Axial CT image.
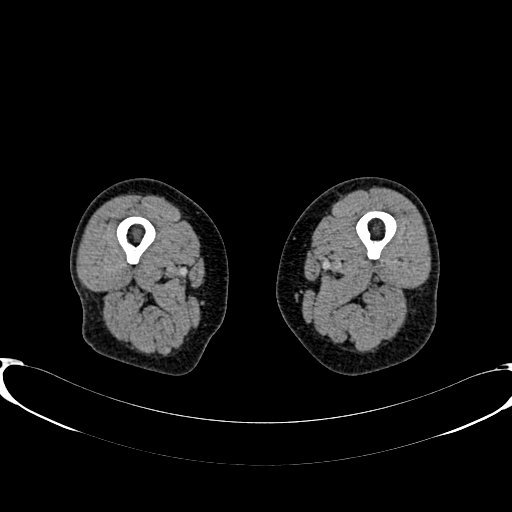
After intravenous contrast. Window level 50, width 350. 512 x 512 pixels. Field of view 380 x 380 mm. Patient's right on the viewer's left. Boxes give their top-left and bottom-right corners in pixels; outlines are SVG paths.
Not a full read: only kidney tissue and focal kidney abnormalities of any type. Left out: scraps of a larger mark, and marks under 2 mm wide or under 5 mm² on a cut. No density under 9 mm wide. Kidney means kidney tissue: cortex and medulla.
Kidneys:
No kidney is on this slice, which lies about 39 cm below the level of the kidneys.